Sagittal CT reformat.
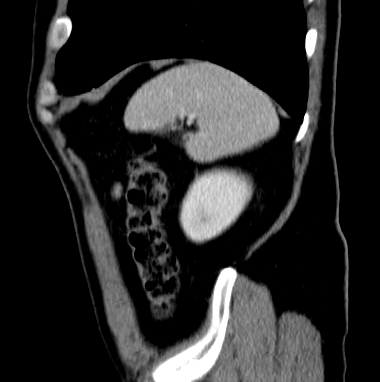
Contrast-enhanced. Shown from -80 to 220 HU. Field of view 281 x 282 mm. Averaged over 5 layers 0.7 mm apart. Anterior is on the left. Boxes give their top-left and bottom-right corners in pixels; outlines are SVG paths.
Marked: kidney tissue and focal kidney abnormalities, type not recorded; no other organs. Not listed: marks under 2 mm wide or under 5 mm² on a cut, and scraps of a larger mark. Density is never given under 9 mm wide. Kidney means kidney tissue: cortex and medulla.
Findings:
The left renal parenchyma is at x1=178 y1=167 x2=255 y2=246.